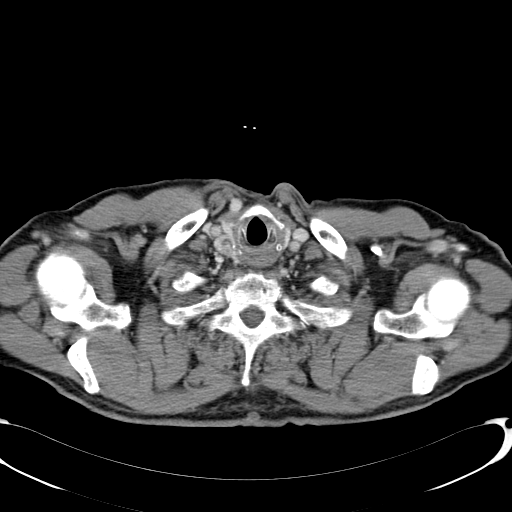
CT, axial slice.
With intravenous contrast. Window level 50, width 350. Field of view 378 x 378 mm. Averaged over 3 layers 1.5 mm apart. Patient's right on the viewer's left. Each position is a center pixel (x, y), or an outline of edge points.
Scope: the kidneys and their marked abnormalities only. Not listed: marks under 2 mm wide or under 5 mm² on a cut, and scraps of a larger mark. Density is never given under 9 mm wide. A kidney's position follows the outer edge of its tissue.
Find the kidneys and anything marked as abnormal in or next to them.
No kidney is on this slice, which lies about 31 cm above the level of the kidneys.